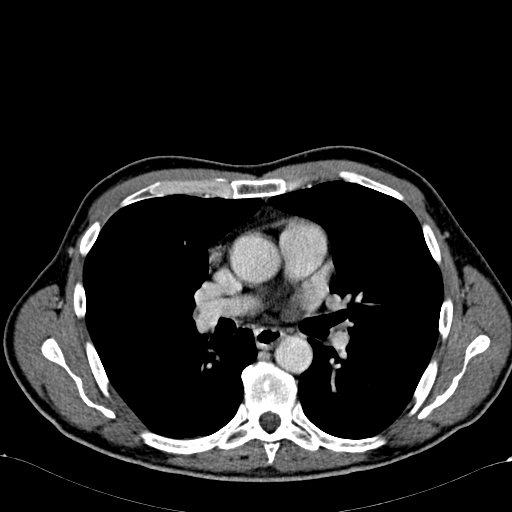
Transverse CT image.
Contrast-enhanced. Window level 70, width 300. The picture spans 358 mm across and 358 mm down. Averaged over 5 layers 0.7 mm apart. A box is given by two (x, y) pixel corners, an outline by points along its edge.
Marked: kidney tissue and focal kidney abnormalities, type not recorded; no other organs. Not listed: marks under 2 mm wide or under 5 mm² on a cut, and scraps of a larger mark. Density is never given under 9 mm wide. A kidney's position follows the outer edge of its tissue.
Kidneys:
This slice is about 15 cm above the level of the kidney and shows no kidney.